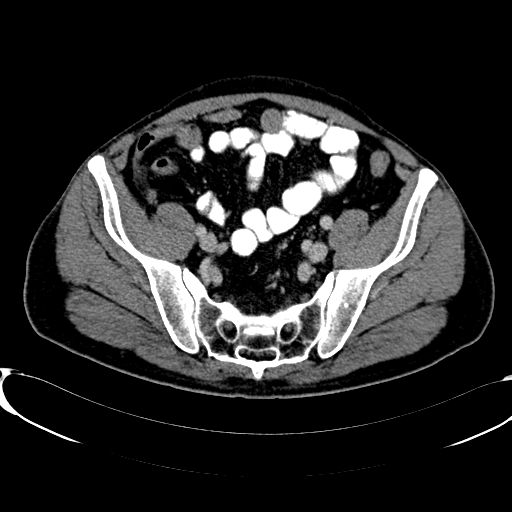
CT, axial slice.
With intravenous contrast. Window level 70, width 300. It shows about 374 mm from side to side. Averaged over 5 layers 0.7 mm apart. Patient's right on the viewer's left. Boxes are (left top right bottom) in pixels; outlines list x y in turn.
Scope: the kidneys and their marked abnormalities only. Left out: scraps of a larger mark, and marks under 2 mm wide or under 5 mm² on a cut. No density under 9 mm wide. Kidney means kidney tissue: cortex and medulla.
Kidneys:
This slice is about 11 cm below the level of the kidneys and shows no kidney.